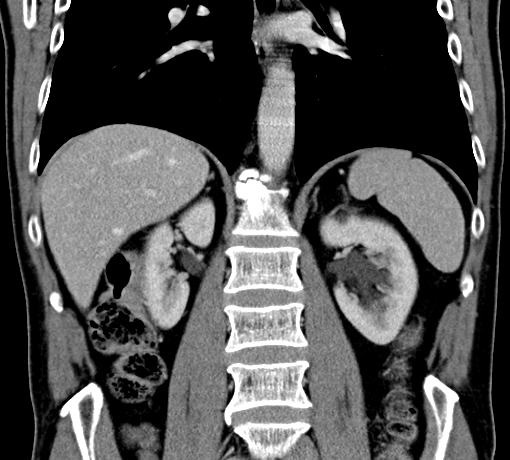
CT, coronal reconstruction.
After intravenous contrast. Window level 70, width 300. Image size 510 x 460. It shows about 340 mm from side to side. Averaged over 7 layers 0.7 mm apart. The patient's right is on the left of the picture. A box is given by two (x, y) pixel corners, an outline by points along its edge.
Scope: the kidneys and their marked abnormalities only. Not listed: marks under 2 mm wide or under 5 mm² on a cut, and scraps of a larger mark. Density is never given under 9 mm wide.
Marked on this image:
Right kidney tissue: in two parts, outline (164, 222) (168, 222) (171, 225) (174, 232) (170, 254) (171, 267) (175, 271) (176, 277) (185, 277) (189, 284) (189, 296) (187, 299) (183, 315) (175, 326) (167, 330) (160, 328) (152, 319) (148, 309) (147, 299) (145, 295) (144, 275) (144, 259) (148, 238) (155, 228) and outline (203, 200) (208, 200) (212, 203) (215, 211) (215, 223) (214, 233) (209, 245) (205, 248) (200, 248) (195, 246) (187, 238) (179, 228) (179, 222) (181, 217) (191, 207). Left kidney (319, 212)-(420, 347).
Abnormality of the left kidney, at (339, 214)-(347, 224); only its edge is cut here.
The right kidney shows no marked abnormality here.